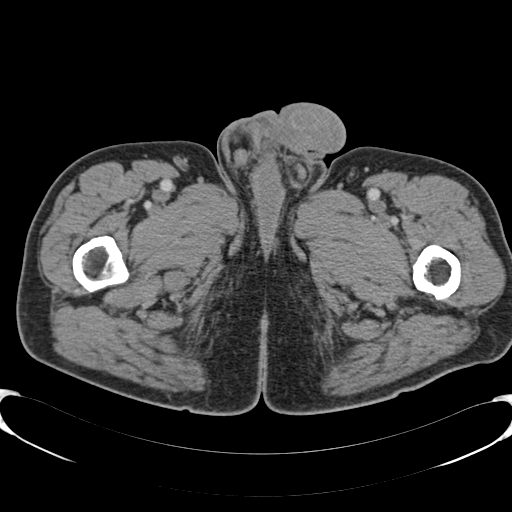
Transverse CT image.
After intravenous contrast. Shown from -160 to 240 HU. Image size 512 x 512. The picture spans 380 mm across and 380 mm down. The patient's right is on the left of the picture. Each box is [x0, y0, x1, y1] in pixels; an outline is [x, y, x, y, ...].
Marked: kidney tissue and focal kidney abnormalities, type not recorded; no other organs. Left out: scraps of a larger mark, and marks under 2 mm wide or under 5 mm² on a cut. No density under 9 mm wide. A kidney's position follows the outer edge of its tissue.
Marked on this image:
This slice is about 25 cm below the level of the kidneys and shows no kidney.